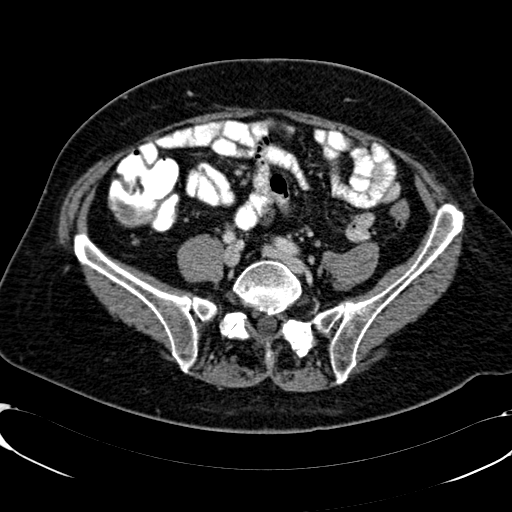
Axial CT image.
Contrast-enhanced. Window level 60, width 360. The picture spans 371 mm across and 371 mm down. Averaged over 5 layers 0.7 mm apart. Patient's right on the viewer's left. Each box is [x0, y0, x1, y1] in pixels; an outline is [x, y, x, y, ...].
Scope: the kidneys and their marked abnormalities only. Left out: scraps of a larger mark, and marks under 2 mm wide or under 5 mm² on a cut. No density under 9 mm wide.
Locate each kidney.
This slice is about 5 cm below the level of the kidneys and shows no kidney.
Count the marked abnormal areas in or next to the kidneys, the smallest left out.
None.